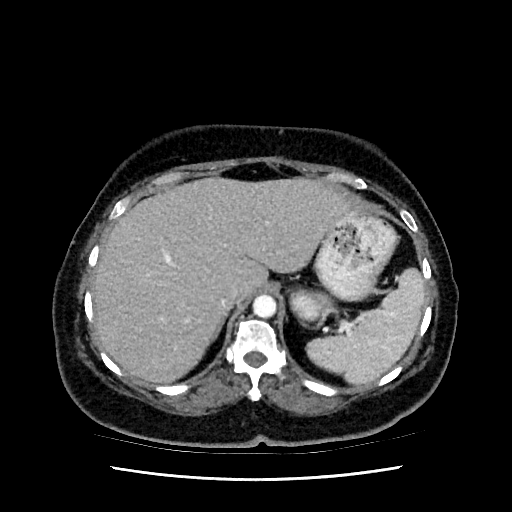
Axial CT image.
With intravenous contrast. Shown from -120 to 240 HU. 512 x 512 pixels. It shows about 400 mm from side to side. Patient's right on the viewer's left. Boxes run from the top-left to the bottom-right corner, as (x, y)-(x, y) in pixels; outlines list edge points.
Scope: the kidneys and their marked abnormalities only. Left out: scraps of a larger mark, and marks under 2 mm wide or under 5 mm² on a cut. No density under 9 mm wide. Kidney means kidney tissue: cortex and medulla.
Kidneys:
This slice is less than 3 cm above the level of the kidneys and shows no kidney.